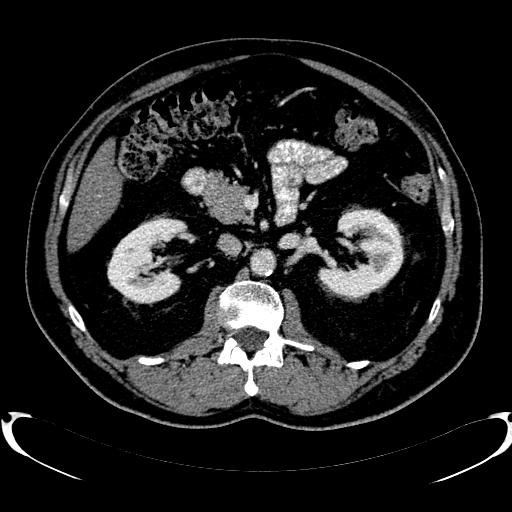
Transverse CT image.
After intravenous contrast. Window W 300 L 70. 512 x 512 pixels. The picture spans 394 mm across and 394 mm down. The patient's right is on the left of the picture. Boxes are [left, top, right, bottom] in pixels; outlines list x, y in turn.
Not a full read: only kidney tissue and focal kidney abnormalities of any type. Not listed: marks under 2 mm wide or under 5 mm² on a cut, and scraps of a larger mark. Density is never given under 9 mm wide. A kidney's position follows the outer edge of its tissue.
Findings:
The right renal parenchyma is at [105, 216, 189, 306], cut through its interpolar region. The left renal parenchyma is at [318, 209, 405, 299], cut through its interpolar region.
The left kidney shows no marked focal abnormality here.